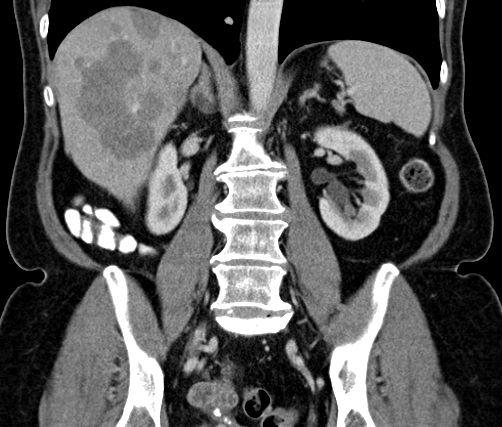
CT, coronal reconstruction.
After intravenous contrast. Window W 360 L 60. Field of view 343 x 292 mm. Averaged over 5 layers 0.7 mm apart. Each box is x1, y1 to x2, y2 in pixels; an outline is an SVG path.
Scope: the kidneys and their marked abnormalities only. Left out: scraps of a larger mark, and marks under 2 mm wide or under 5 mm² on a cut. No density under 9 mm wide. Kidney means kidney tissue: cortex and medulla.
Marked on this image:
Right kidney tissue: x1=145 y1=143 x2=190 y2=237. Left kidney tissue: x1=313 y1=125 x2=391 y2=242.
No focal abnormality is recorded in either kidney on this cut.